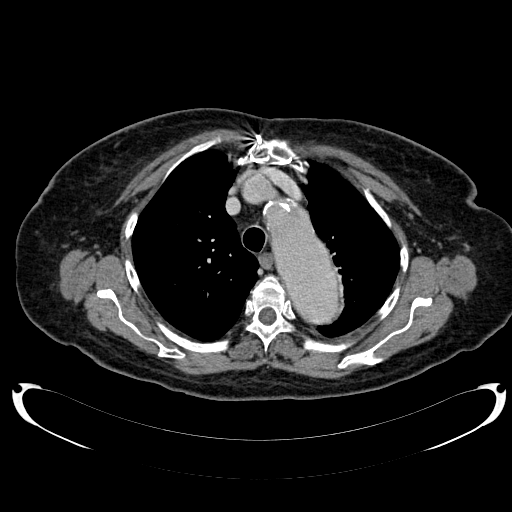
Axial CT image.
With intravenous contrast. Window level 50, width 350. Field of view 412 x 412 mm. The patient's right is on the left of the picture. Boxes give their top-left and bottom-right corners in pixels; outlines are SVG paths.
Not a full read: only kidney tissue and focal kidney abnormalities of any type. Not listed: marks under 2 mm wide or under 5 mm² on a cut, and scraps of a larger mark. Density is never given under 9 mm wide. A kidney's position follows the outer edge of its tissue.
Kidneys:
No kidney is on this slice, which lies about 20 cm above the level of the kidneys.